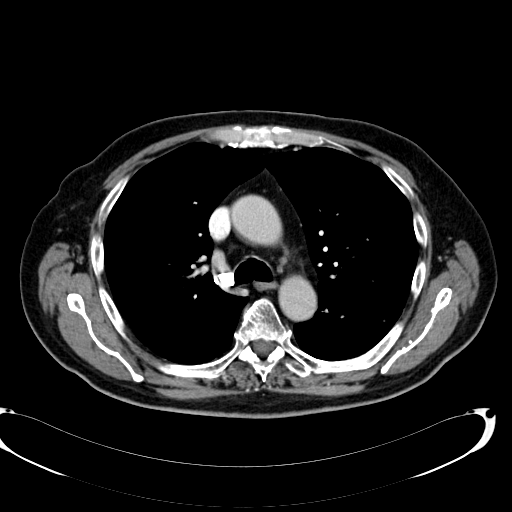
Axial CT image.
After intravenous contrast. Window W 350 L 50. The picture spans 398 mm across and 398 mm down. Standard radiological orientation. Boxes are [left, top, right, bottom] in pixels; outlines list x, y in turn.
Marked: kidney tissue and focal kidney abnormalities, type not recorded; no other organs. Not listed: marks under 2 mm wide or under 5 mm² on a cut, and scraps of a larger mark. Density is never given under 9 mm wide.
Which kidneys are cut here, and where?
This slice is roughly 17 cm above the level of the kidneys and shows no kidney.
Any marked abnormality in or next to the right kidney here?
No.
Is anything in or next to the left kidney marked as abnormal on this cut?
No.